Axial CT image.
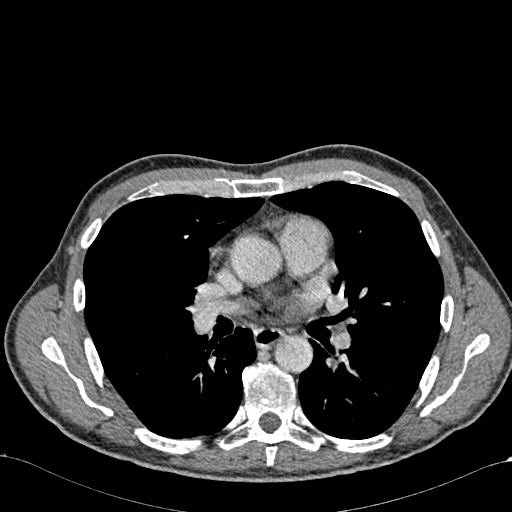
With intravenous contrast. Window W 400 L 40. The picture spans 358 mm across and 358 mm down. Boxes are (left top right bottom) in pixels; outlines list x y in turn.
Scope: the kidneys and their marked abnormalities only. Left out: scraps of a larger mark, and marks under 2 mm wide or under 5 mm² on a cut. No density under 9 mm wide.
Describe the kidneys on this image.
This slice is about 15 cm above the level of the kidney and shows no kidney.